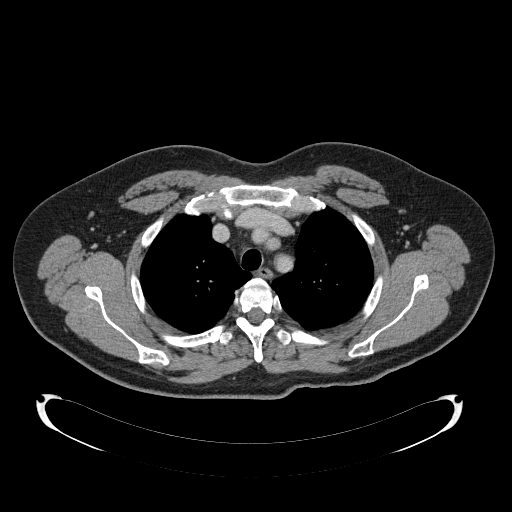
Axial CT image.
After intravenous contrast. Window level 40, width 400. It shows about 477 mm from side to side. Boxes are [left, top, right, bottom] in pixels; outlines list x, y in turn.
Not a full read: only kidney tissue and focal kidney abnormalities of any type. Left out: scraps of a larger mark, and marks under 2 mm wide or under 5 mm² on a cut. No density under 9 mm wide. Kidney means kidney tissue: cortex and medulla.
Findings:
The slice lies above the level of the kidneys, by roughly 21 cm; no kidney tissue is cut.